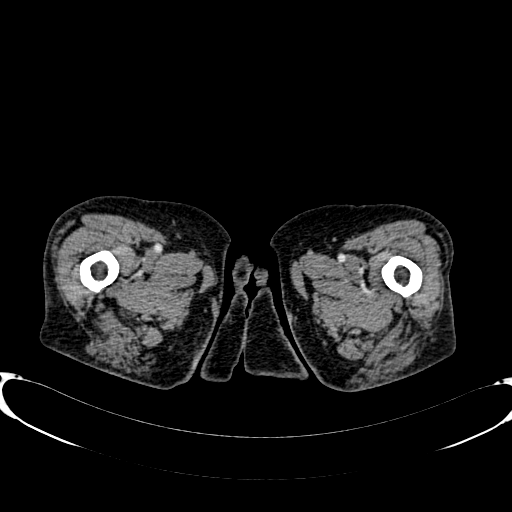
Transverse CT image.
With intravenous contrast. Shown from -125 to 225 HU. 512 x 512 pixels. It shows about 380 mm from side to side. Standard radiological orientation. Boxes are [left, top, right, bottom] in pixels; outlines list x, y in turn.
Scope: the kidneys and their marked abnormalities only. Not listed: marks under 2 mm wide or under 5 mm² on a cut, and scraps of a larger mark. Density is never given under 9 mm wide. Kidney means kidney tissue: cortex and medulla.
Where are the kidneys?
No kidney is on this slice, which lies about 23 cm below the level of the kidney.
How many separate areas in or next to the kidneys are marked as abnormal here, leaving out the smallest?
None.